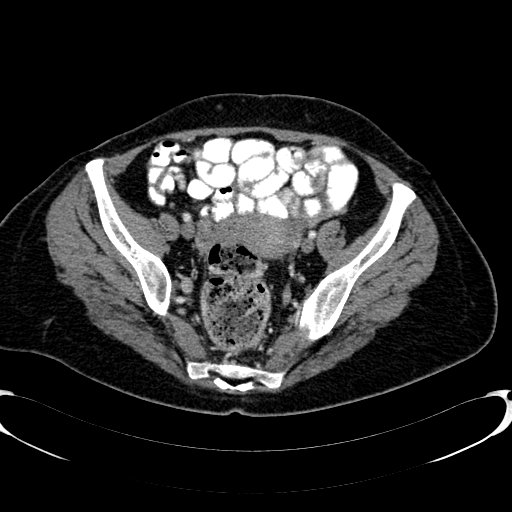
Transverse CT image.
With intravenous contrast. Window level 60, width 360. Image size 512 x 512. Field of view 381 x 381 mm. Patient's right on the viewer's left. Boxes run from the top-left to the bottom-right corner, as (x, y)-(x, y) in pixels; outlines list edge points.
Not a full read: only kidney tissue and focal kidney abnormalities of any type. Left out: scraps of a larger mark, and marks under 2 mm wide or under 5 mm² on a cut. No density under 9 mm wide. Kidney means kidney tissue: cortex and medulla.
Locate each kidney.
No kidney is on this slice, which lies about 10 cm below the level of the kidneys.
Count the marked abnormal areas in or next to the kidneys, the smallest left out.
None.